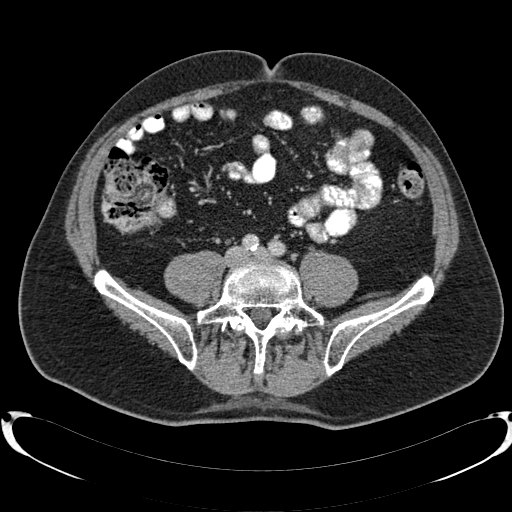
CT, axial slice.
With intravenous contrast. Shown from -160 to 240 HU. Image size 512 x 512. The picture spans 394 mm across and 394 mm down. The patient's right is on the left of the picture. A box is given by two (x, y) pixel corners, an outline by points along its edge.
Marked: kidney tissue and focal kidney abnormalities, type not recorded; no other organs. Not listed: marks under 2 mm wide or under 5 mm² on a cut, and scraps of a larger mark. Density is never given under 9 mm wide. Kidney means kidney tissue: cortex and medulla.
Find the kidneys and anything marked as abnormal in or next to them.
The slice lies below the level of the kidneys, by about 4 cm; no kidney tissue is cut.